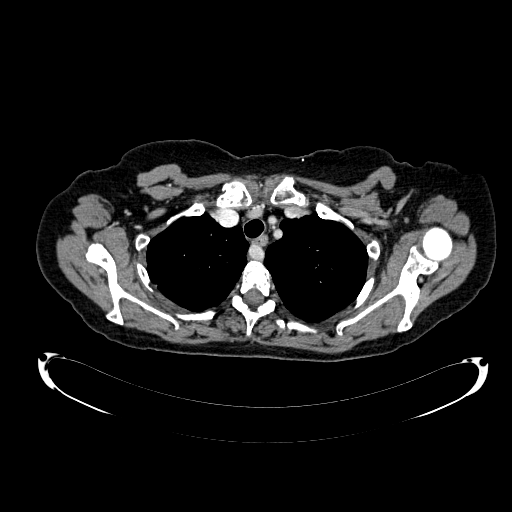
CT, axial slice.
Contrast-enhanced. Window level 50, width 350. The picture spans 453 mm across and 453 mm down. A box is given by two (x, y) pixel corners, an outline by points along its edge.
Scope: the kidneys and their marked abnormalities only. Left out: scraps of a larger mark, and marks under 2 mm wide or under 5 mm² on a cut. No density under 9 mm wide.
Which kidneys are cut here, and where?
This slice is about 23 cm above the level of the kidneys and shows no kidney.
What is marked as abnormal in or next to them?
None.